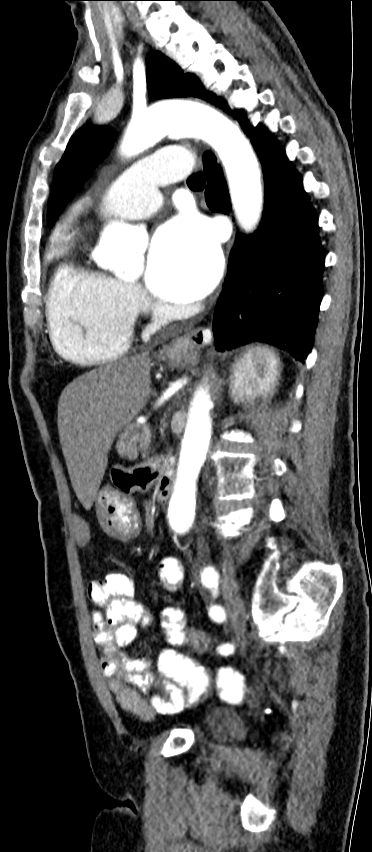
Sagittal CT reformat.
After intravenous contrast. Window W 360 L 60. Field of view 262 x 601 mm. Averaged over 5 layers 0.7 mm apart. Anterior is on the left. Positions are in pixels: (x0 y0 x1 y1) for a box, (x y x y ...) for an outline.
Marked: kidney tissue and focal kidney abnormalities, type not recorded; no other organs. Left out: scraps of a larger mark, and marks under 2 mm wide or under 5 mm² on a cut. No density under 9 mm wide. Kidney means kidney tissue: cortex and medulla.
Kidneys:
Left kidney tissue: outline (256 347 265 347 271 349 277 354 278 359 281 362 277 369 276 383 273 386 273 393 270 396 269 400 265 395 259 393 252 399 245 399 238 394 233 393 230 389 230 379 232 376 235 361 243 351).
No focal abnormality is recorded in the left kidney on this cut.